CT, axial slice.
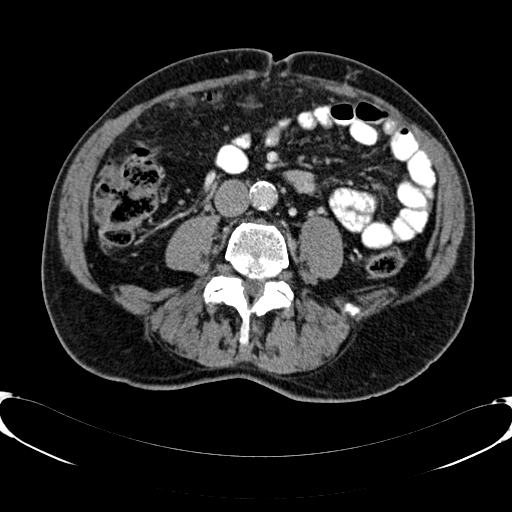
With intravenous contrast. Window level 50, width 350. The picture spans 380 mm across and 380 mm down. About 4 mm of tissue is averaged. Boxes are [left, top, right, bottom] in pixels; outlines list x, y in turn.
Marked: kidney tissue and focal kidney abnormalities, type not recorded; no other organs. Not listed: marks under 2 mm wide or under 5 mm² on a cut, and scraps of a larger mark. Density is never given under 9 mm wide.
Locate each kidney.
This slice is less than 3 cm below the level of the kidneys and shows no kidney.
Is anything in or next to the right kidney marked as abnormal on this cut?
No.
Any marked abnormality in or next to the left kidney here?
No.